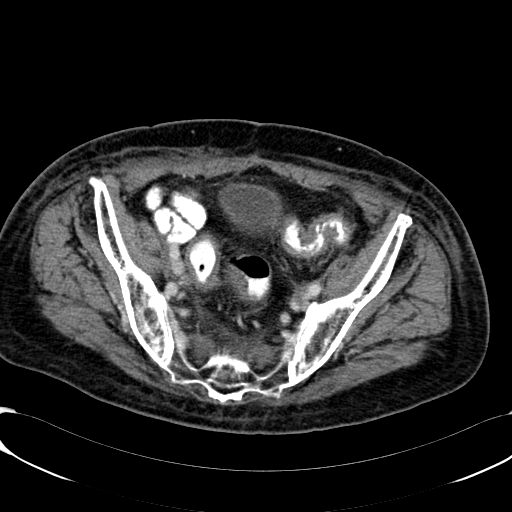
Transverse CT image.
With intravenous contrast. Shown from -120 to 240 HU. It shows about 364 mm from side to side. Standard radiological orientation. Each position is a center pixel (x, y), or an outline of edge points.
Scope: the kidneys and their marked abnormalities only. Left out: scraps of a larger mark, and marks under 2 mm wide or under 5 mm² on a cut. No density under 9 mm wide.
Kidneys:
The slice lies below the level of the kidneys, by about 9 cm; no kidney tissue is cut.